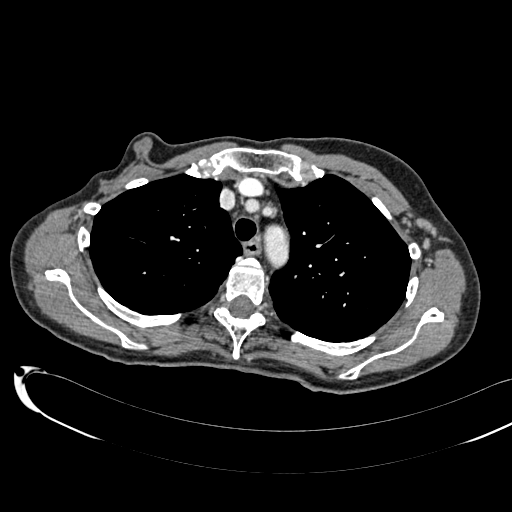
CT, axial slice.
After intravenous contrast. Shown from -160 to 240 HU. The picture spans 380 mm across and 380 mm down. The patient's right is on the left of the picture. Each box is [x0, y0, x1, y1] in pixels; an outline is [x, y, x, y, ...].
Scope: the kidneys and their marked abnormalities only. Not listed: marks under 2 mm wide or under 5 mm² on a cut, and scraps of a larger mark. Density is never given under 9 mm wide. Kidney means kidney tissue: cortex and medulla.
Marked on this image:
No kidney is on this slice, which lies about 18 cm above the level of the kidneys.